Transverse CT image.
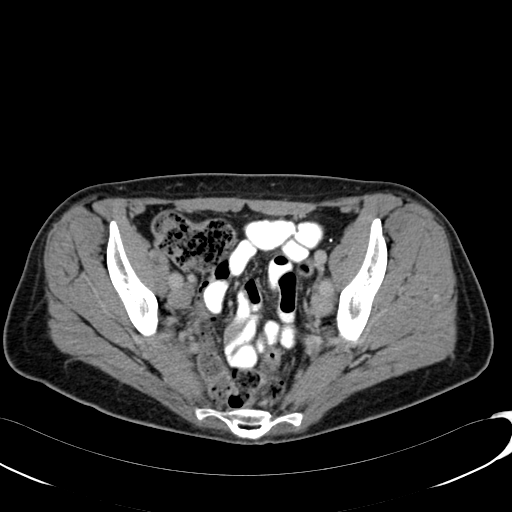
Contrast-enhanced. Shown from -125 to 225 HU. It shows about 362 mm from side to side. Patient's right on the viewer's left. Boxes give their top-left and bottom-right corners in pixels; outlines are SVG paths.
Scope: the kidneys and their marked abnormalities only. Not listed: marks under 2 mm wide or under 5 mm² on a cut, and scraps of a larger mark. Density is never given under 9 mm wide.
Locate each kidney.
No kidney is on this slice, which lies about 13 cm below the level of the kidneys.
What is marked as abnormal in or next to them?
None.